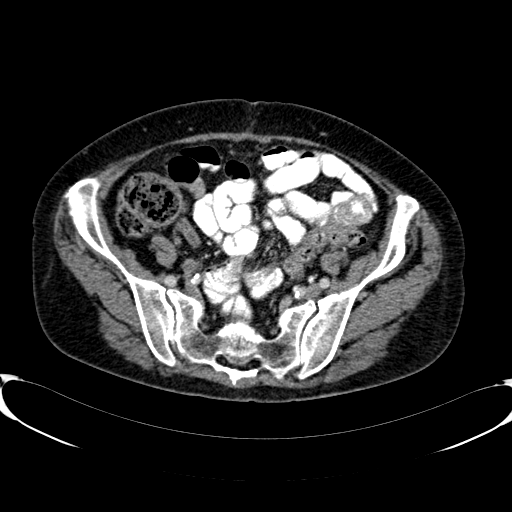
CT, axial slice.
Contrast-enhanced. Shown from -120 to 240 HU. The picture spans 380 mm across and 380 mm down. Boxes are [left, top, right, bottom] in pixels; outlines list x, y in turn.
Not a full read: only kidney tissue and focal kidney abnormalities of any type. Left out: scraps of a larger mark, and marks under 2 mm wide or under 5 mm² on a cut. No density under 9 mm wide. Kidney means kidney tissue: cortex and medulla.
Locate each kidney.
The slice lies below the level of the kidney, by roughly 5 cm; no kidney tissue is cut.
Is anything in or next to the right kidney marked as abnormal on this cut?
No.
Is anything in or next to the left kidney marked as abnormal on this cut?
No.